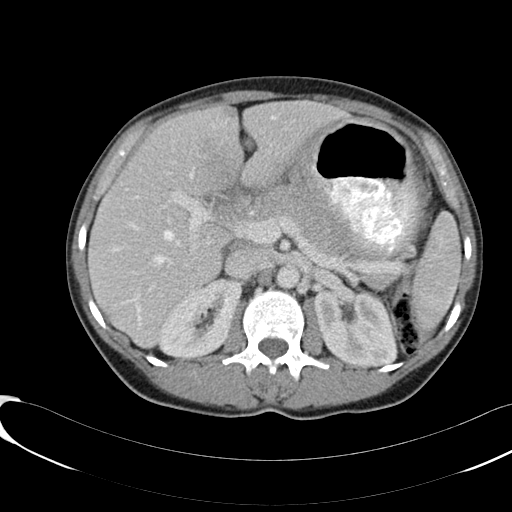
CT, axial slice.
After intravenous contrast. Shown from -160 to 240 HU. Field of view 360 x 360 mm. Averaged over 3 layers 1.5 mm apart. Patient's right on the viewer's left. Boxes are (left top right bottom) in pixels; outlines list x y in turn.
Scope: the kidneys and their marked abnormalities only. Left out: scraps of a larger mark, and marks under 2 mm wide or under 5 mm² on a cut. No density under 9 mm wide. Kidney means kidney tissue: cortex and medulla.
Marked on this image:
Right kidney tissue: outline (222 279 236 282 239 286 241 286 242 289 239 302 235 307 235 316 233 317 233 320 230 322 227 336 227 330 226 330 225 343 217 348 215 351 211 351 210 353 199 357 178 358 166 355 161 348 161 336 165 321 168 318 169 314 171 313 171 311 186 296 188 296 192 292 202 289 208 284 217 282 218 280). Left kidney tissue: outline (321 292 335 292 340 297 340 303 341 308 343 310 344 318 348 322 351 319 354 319 354 298 358 294 369 294 380 301 384 306 387 315 390 319 393 335 397 346 397 356 393 363 392 362 391 364 382 366 354 366 352 364 346 363 341 358 331 353 324 343 316 311 316 296), at the level of its interpolar region.
No focal abnormality is marked in either kidney on this image.